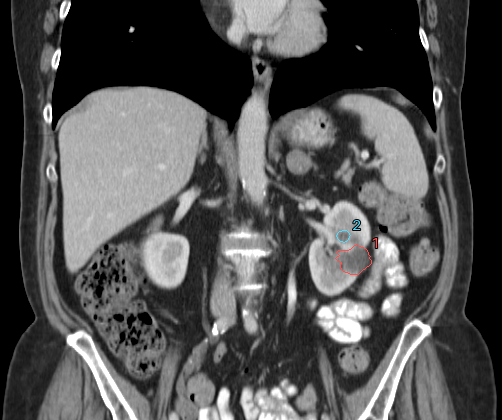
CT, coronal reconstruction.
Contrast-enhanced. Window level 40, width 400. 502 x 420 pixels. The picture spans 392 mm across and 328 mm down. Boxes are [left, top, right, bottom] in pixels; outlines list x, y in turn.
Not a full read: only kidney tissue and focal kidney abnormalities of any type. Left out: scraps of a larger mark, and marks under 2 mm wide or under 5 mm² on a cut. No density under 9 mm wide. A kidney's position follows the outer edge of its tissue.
Right kidney tissue: outline [157, 220, 160, 220, 158, 227, 158, 229, 160, 231, 164, 231, 171, 234, 182, 234, 188, 240, 190, 247, 188, 266, 184, 278, 178, 287, 172, 289, 161, 288, 158, 286, 149, 277, 143, 263, 142, 246, 149, 233, 151, 232, 154, 223]. Left kidney tissue: outline [341, 200, 346, 200, 354, 204, 362, 211, 370, 225, 371, 235, 367, 245, 367, 249, 363, 250, 356, 247, 350, 252, 342, 252, 341, 257, 338, 259, 343, 262, 343, 268, 352, 273, 358, 273, 357, 278, 347, 289, 341, 293, 336, 295, 326, 295, 322, 294, 318, 290, 312, 278, 309, 267, 309, 251, 311, 244, 318, 238, 321, 238, 323, 241, 327, 251, 333, 250, 331, 245, 324, 235, 324, 218, 325, 214, 336, 203].
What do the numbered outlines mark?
1. 26 by 21 mm focal abnormality of the left kidney, lateral part, about 20 HU inside, hypodense to the adjacent parenchyma (80 HU).
2. Focal abnormality of the left kidney, 8 by 7 mm.